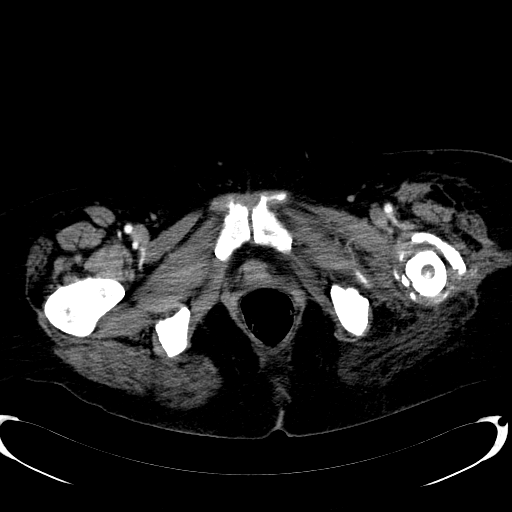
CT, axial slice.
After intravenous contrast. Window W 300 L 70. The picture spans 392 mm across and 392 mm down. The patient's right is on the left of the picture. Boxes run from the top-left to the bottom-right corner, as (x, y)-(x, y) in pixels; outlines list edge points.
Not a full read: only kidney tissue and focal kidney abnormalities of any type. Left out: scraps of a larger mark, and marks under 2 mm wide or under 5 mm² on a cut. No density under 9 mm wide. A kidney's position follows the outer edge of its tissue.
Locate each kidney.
The slice lies below the level of the kidneys, by roughly 22 cm; no kidney tissue is cut.
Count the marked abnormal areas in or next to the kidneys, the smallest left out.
None.